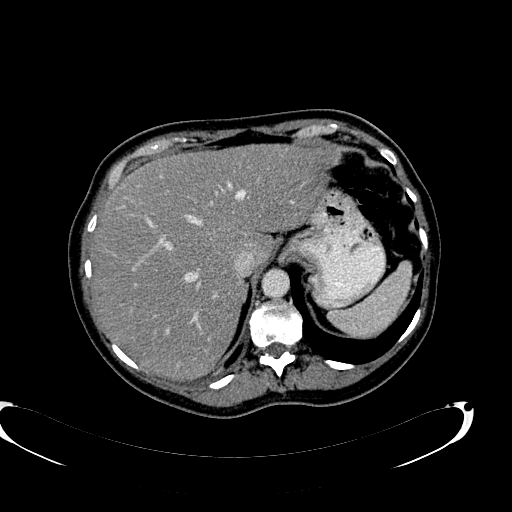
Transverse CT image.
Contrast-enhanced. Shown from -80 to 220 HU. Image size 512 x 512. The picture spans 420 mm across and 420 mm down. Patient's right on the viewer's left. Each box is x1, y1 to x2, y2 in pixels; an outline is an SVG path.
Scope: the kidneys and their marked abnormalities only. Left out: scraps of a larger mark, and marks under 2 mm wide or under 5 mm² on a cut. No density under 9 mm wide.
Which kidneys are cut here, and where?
This slice is less than 3 cm above the level of the kidneys and shows no kidney.
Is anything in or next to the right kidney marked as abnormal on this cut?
No.
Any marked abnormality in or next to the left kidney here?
No.